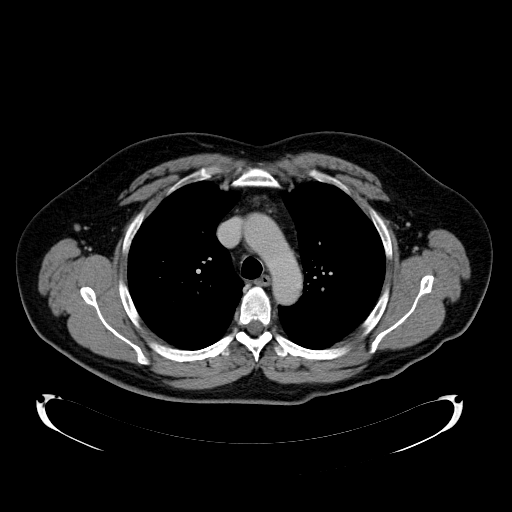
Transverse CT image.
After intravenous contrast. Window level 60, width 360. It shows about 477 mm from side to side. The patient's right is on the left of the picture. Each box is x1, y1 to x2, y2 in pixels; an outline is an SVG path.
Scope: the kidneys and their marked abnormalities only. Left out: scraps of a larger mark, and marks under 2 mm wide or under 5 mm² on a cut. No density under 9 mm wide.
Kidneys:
This slice is about 19 cm above the level of the kidneys and shows no kidney.